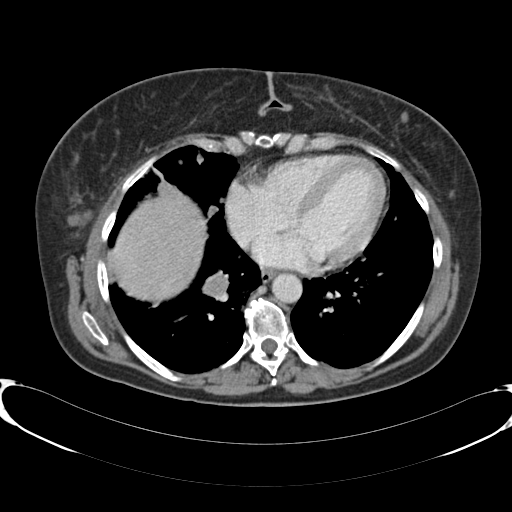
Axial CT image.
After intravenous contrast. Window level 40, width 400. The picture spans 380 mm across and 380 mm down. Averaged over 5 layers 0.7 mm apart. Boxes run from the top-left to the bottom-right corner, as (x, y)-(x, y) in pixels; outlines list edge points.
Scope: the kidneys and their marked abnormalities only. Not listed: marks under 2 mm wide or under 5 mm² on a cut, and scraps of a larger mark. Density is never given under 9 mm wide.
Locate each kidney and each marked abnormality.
No kidney is on this slice, which lies about 6 cm above the level of the kidneys.